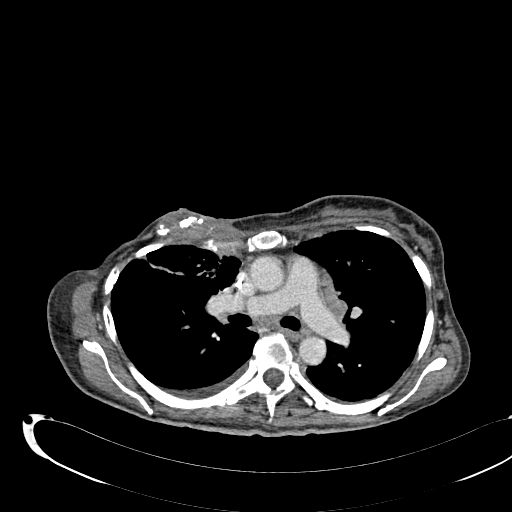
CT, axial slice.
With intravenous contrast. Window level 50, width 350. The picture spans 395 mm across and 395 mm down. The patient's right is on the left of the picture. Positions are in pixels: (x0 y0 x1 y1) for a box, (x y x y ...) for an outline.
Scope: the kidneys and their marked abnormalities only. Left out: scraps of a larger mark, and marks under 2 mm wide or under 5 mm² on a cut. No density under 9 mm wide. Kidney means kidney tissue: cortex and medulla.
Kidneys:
No kidney is on this slice, which lies roughly 13 cm above the level of the kidneys.